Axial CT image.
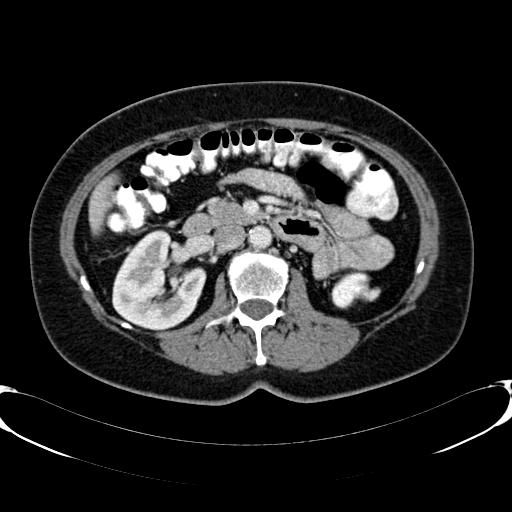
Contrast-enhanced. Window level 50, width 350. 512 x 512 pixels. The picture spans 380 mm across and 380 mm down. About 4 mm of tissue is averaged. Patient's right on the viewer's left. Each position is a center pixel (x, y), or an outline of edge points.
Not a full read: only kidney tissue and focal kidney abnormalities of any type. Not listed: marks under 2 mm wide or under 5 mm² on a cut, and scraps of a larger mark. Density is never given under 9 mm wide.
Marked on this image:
Right kidney tissue: outline (154, 230) (161, 230) (171, 237) (171, 245) (168, 249) (167, 254) (167, 267) (163, 272) (165, 274) (165, 281) (164, 285) (157, 292) (156, 296) (153, 299) (155, 302) (169, 302) (174, 296) (174, 293) (182, 285) (184, 272) (191, 272) (195, 268) (200, 267) (207, 273) (206, 283) (193, 311) (177, 325) (164, 330) (150, 330) (146, 329) (143, 326) (138, 326) (129, 321) (123, 320) (115, 311) (112, 304) (113, 282) (123, 260) (136, 242) (141, 240) (147, 234), cut through its middle third. The left kidney is absent.
No lesion is recorded in the right kidney on this cut.